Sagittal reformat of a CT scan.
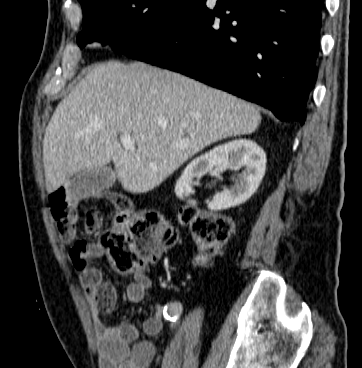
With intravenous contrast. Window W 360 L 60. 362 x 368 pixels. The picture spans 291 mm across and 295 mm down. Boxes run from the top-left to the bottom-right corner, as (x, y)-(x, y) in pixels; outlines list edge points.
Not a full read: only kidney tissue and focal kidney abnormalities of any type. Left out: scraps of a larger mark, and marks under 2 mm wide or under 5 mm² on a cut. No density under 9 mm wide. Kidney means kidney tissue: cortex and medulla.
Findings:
Right kidney (173, 136)-(268, 213).
No focal abnormality is marked in the right kidney on this image.